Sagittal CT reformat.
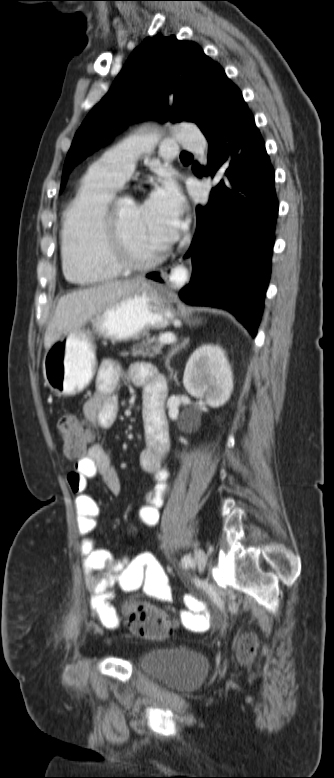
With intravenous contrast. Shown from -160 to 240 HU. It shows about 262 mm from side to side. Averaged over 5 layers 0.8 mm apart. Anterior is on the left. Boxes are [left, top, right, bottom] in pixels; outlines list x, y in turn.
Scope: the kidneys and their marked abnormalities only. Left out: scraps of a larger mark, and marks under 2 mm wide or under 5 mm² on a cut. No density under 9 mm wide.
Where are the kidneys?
The left renal parenchyma is at [182, 342, 235, 410].
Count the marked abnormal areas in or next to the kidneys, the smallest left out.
None.
No focal abnormality is recorded in the left kidney on this cut.